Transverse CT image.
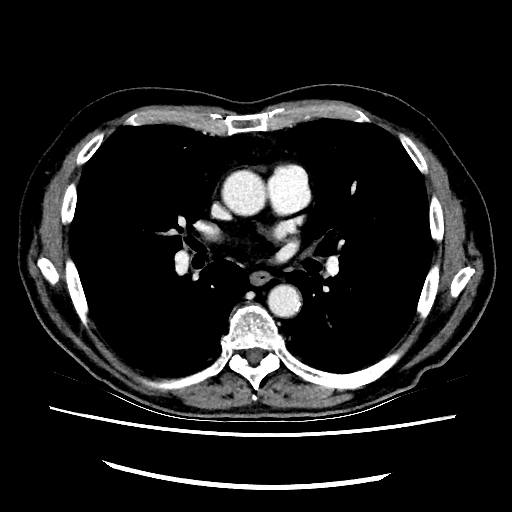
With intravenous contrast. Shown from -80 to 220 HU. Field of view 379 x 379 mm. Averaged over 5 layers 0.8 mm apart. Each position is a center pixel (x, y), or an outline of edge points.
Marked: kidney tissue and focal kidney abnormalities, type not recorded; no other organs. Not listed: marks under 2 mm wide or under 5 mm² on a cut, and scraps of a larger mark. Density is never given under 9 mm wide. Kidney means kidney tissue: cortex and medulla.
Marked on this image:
This slice is roughly 14 cm above the level of the kidneys and shows no kidney.